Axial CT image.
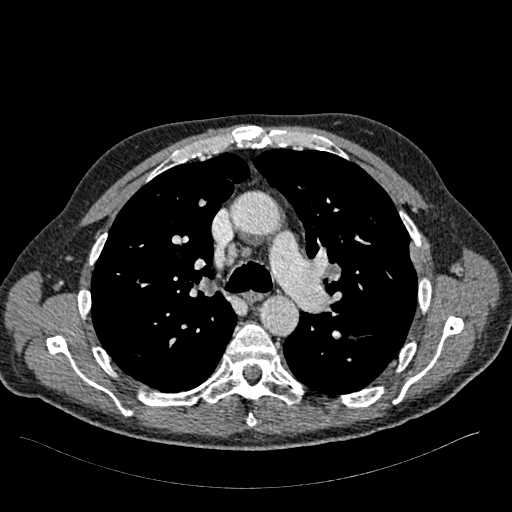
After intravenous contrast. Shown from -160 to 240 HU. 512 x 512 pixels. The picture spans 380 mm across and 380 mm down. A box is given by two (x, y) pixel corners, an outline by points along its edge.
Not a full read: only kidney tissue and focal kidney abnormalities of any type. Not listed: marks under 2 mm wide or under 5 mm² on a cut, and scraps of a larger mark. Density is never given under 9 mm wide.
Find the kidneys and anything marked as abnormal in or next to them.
The slice lies above the level of the kidneys, by roughly 18 cm; no kidney tissue is cut.